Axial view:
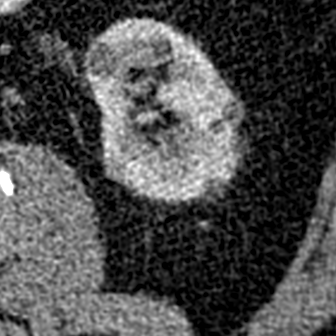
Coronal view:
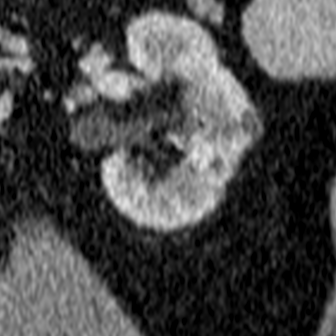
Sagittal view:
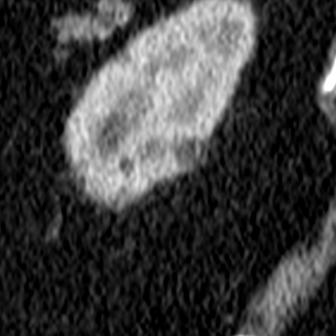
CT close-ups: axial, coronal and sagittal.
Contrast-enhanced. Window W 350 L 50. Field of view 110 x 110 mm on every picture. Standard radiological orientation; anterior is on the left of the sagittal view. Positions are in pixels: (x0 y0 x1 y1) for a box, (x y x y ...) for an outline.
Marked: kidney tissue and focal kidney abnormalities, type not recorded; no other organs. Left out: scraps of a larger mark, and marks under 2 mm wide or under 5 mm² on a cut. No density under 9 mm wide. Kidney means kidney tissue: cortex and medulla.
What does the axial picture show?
Left kidney tissue: outline (122 19 149 19 151 21 158 21 180 31 187 38 191 38 207 58 214 63 214 68 226 82 237 102 227 103 223 108 224 119 222 121 218 119 213 120 209 124 209 129 216 134 219 134 223 130 226 121 232 124 238 124 240 157 233 166 227 179 218 175 206 177 200 183 199 196 189 203 165 203 163 205 155 201 149 201 141 196 136 196 118 180 118 176 104 159 104 107 97 95 97 90 87 80 85 74 90 72 96 76 107 76 118 68 120 63 118 54 107 43 99 42 99 37).
The left kidney has a focal abnormality of 12 by 11 mm, anteromedial part, at (85 39 122 78); mean about 35 HU, hypodense to the adjacent parenchyma (90 HU). The left kidney has a focal abnormality of 6 by 5 mm, anterior part, at (152 39 173 57). Focal abnormality of the left kidney, at (198 173 230 203); seen only at its margin on this cut. Focal abnormality of the left kidney, lateral part, 5 by 5 mm, at (207 117 227 136). 8 by 8 mm focal abnormality of the left kidney, lateral part, at (221 101 247 126).
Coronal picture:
Left kidney tissue: outline (149 13 168 13 187 18 210 38 217 50 219 59 239 82 249 99 249 107 235 123 213 115 213 119 222 123 217 129 229 131 237 126 253 138 242 157 242 162 237 168 225 197 218 207 195 227 183 228 166 235 139 227 129 219 124 218 111 203 104 185 105 158 127 160 143 172 156 174 170 172 183 148 187 133 184 89 182 83 177 78 168 81 147 80 133 66 130 60 130 31 140 17).
The left kidney has a focal abnormality of 5 by 5 mm, lateral part, at (207 157 226 177). Left renal focal abnormality, outline (247 108 253 108 263 115 264 130 261 135 248 136 239 127 235 127 229 132 216 130 217 127 222 124 220 123 212 120 211 115 216 114 222 118 225 118 229 121 234 123 238 120 243 111); only its edge is cut here.
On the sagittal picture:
Left kidney tissue: outline (210 0 234 0 246 4 254 32 249 61 239 76 235 92 224 116 217 129 207 140 198 136 178 136 174 139 171 147 171 154 178 171 162 185 149 192 143 199 135 201 124 208 106 207 100 201 89 197 80 186 74 175 71 160 67 152 69 124 73 116 76 102 95 74 107 64 122 57 144 33 168 20 182 9 195 3).
Focal abnormality of the left kidney, 15 by 10 mm, at (95 111 128 156). The left kidney has a focal abnormality of 5 by 4 mm, at (118 157 135 177). Focal abnormality of the left kidney, at (169 134 210 174); only its edge is cut here.
Axial (207 117 227 136), coronal (207 157 226 177) and sagittal (118 157 135 177) show the same focal abnormality: left kidney, lateral part, at the junction of the lower pole and mid portion, 5 mm wide, 5 mm deep and 5 mm tall on these cuts.